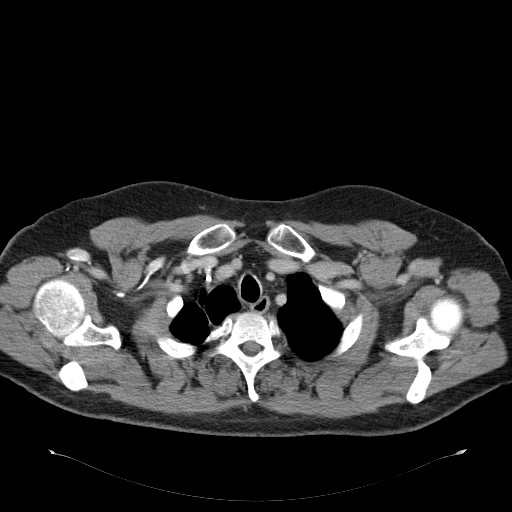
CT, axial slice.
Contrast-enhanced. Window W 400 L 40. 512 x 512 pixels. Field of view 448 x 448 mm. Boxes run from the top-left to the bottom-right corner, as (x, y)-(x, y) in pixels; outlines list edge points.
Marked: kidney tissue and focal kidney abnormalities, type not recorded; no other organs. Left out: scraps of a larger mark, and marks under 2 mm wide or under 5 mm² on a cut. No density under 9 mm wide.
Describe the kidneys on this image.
The slice lies above the level of the kidneys, by about 27 cm; no kidney tissue is cut.